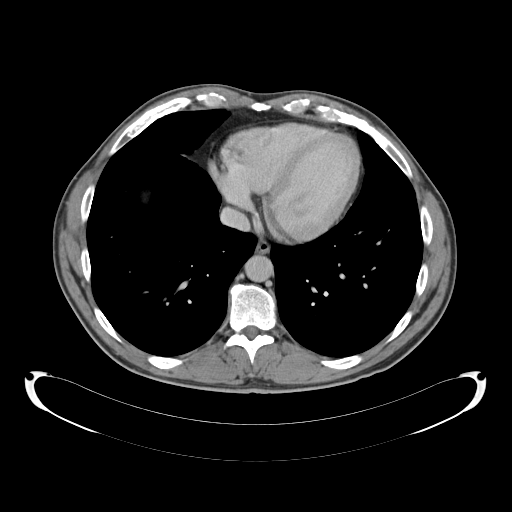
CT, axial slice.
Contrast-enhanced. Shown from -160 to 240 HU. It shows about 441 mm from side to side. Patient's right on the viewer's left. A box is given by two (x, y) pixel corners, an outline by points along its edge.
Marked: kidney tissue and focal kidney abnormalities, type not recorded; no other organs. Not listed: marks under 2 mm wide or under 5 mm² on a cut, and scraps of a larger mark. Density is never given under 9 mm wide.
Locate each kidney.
No kidney is on this slice, which lies about 8 cm above the level of the kidneys.
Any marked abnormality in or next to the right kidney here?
No.
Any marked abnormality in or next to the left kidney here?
No.